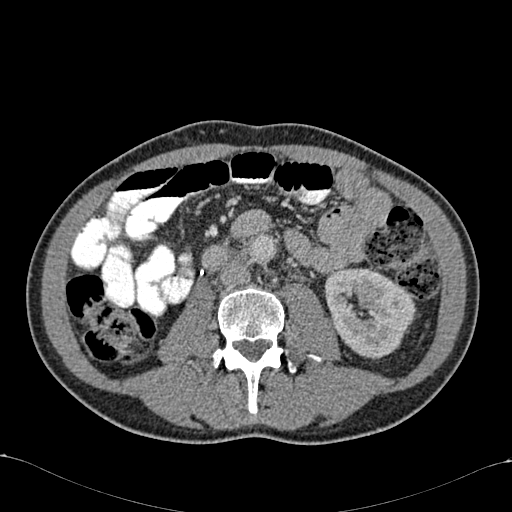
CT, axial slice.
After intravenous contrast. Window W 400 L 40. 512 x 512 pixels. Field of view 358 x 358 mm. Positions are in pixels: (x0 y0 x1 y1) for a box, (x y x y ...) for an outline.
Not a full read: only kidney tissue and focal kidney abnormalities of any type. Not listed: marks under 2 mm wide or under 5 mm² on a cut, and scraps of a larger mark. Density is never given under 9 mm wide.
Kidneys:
The right kidney is absent. Left kidney tissue: outline (348 269 375 270 381 275 388 277 393 282 398 283 401 287 403 287 407 292 409 292 412 295 412 299 416 307 415 319 410 324 409 329 406 331 399 348 390 355 384 356 383 358 379 359 366 358 365 356 359 355 343 342 340 338 338 331 336 330 335 324 333 323 332 314 330 313 328 306 328 301 326 300 326 280 329 276), cut through its lower third.
No focal abnormality is marked in the left kidney on this image.